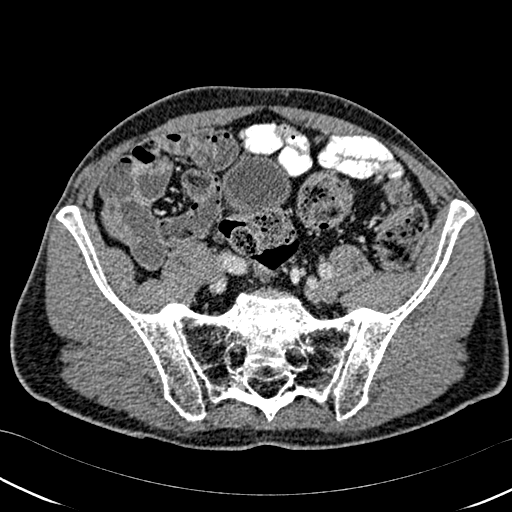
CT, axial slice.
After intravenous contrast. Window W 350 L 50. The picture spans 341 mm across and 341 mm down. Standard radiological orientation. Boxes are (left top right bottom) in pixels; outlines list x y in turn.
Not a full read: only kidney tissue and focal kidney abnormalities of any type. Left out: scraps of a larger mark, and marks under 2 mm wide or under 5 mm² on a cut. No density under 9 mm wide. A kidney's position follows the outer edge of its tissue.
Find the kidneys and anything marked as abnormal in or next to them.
This slice is about 9 cm below the level of the kidneys and shows no kidney.